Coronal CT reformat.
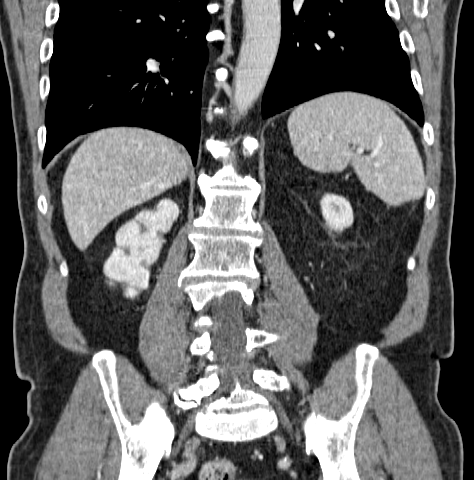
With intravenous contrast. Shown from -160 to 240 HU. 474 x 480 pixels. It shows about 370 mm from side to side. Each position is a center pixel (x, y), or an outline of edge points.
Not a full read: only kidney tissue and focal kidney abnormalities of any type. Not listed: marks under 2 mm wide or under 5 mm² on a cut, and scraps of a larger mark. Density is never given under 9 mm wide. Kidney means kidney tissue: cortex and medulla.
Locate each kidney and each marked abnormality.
The right kidney is not seen on this cut. Left kidney tissue: outline (324, 194) (339, 194) (347, 198) (347, 200) (351, 204) (353, 211) (353, 223) (349, 228) (343, 232) (334, 232) (326, 228) (324, 218) (321, 213) (320, 204) (321, 198).
The left kidney shows no marked focal abnormality here.